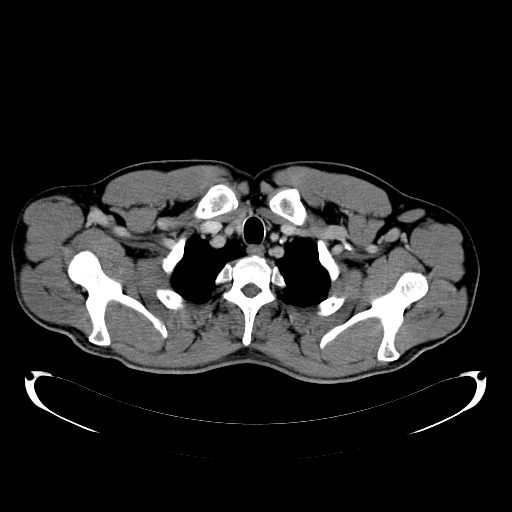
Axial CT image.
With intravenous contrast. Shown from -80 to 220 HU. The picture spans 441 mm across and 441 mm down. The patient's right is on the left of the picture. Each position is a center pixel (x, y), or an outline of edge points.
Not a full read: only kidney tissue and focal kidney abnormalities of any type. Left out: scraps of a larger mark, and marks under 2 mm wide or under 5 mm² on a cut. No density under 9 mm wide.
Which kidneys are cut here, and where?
This slice is roughly 27 cm above the level of the kidneys and shows no kidney.
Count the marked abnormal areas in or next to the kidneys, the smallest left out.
None.